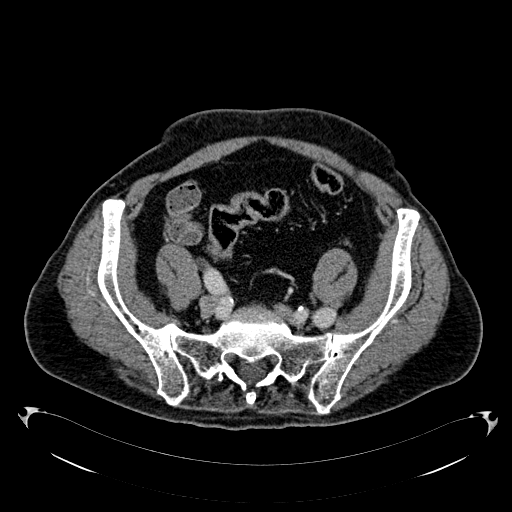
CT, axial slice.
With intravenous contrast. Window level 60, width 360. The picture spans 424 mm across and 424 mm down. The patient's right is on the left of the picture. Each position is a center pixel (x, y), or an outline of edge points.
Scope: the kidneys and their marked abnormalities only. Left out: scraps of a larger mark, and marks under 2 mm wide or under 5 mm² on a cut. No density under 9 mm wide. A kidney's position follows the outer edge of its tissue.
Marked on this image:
No kidney is on this slice, which lies about 8 cm below the level of the kidney.